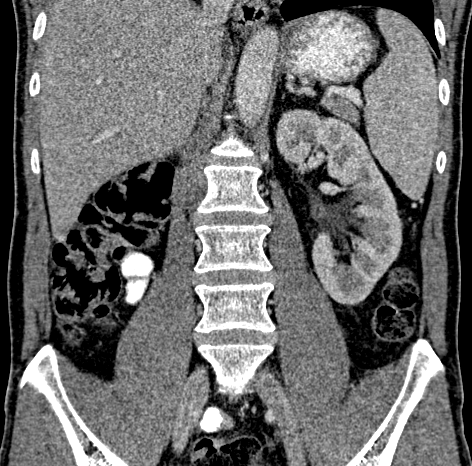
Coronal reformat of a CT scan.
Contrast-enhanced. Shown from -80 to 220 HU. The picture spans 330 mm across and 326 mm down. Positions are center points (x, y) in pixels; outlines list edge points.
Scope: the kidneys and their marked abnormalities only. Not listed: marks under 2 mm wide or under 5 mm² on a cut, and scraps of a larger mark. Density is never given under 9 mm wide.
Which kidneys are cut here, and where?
There is no right kidney. Left kidney tissue: outline (292, 109) (310, 110) (322, 117) (336, 117) (347, 122) (349, 125) (352, 126) (362, 137) (370, 155) (375, 161) (378, 169) (390, 187) (395, 202) (397, 204) (398, 215) (400, 217) (402, 227) (402, 243) (400, 253) (397, 259) (377, 283) (371, 294) (361, 303) (354, 307) (344, 306) (332, 299) (328, 295) (325, 288) (322, 285) (321, 280) (315, 272) (314, 261) (312, 259) (312, 244) (314, 242) (315, 237) (319, 233) (327, 231) (331, 236) (332, 245) (337, 253) (338, 261) (347, 266) (349, 266) (351, 264) (351, 256) (355, 251) (355, 238) (362, 234) (361, 225) (363, 220) (357, 213) (357, 208) (360, 205) (360, 204) (354, 199) (354, 194) (351, 188) (348, 186) (342, 186) (328, 172) (328, 152) (324, 147) (321, 146) (314, 153) (310, 153) (302, 162) (297, 163) (295, 165) (288, 163) (279, 153) (277, 146) (278, 122) (285, 112).
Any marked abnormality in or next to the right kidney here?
No.
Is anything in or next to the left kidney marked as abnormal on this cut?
No. The left kidney shows no marked focal lesion here.